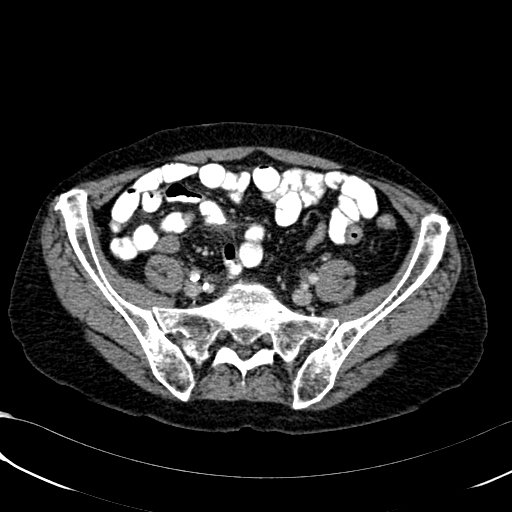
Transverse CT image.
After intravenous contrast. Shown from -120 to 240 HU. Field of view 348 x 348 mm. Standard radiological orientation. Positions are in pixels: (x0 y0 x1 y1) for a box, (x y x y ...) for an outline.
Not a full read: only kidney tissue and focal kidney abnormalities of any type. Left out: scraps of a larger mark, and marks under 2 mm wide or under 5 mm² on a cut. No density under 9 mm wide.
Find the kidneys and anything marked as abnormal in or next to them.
No kidney is on this slice, which lies about 6 cm below the level of the kidneys.